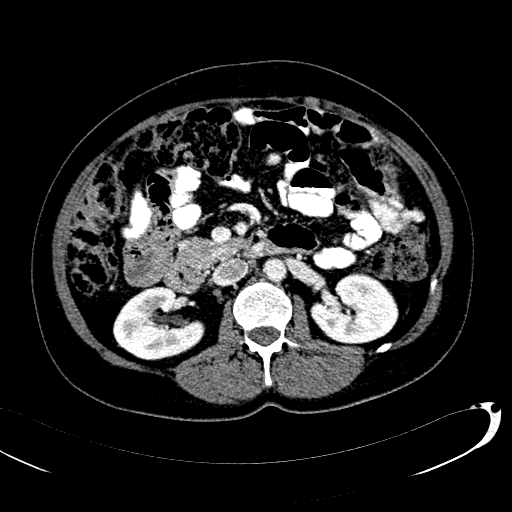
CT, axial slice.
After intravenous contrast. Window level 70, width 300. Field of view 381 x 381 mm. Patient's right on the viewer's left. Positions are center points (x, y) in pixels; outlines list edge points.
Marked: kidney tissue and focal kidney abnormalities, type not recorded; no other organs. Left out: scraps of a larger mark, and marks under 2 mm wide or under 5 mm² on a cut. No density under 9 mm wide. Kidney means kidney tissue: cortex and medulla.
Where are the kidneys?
Right kidney tissue: outline (156, 287) (164, 287) (165, 289) (173, 291) (175, 294) (175, 302) (169, 309) (158, 308) (154, 310) (149, 315) (148, 317) (150, 321) (152, 321) (158, 327) (168, 327) (170, 329) (184, 329) (185, 325) (195, 323) (196, 321) (199, 321) (203, 324) (204, 331) (203, 336) (200, 338) (198, 343) (194, 347) (189, 348) (187, 351) (178, 353) (177, 355) (173, 356) (161, 357) (160, 359) (142, 359) (141, 357) (134, 356) (132, 353) (126, 351) (118, 344) (113, 334) (113, 327) (116, 321) (116, 317) (121, 312) (122, 308) (132, 298) (143, 291), cut through its mid portion. Left kidney tissue: outline (351, 274) (367, 275) (368, 277) (374, 278) (375, 280) (379, 281) (391, 293) (398, 308) (397, 321) (395, 322) (395, 325) (391, 331) (387, 335) (379, 337) (378, 339) (372, 341) (368, 341) (367, 343) (343, 343) (342, 341) (332, 339) (322, 329) (318, 327) (316, 321) (312, 316) (312, 308) (316, 304) (327, 305) (324, 307) (332, 311) (339, 311) (342, 313) (351, 314) (349, 316) (350, 317) (354, 317) (356, 315) (357, 310) (354, 307) (356, 307) (344, 304) (336, 292) (336, 286) (339, 283) (339, 281) (346, 277) (347, 275), cut through its mid portion.
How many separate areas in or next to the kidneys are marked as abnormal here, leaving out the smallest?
None.
No focal abnormality is recorded in either kidney on this cut.